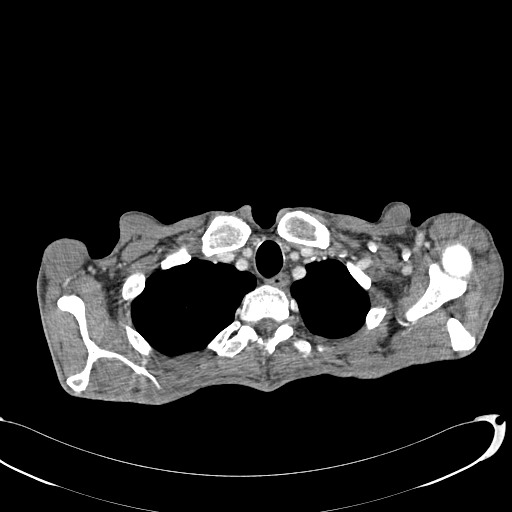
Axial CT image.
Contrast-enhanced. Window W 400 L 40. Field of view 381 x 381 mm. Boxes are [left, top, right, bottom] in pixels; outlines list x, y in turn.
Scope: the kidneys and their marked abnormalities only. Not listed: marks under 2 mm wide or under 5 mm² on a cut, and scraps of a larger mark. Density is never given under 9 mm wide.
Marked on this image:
No kidney is on this slice, which lies about 30 cm above the level of the kidney.